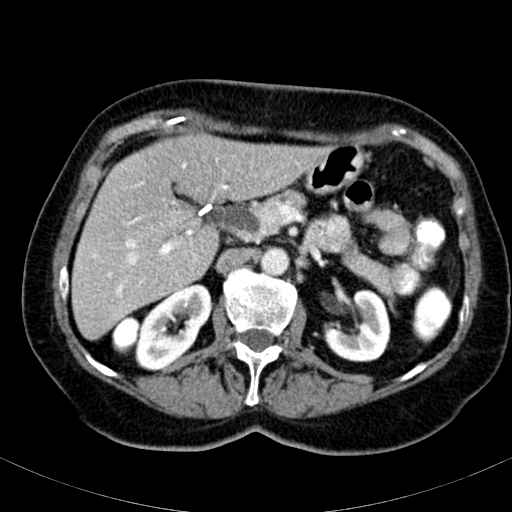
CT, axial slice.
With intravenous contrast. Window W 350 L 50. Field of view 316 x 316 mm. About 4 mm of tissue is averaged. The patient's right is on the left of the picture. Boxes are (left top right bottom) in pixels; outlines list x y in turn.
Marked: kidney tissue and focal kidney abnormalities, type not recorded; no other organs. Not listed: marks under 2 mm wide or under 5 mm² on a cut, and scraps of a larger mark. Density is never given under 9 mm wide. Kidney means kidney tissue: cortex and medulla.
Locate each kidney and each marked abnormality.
Right kidney (134 283 213 373). The left renal parenchyma is at (324 288 391 364), at the level of its mid portion.
No focal lesion is recorded in either kidney on this cut.